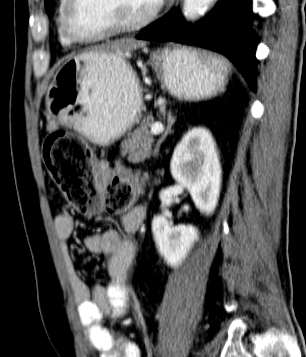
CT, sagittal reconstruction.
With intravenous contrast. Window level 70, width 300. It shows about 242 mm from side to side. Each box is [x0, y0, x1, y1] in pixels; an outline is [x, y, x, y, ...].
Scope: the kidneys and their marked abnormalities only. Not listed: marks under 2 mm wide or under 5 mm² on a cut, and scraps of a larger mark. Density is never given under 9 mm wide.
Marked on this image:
Left kidney tissue: in two parts, outline [157, 215, 165, 215, 170, 222, 170, 226, 173, 228, 184, 224, 193, 226, 197, 231, 196, 238, 189, 250, 182, 260, 175, 266, 167, 264, 157, 249, 152, 230, 153, 218] and outline [196, 127, 204, 127, 209, 131, 213, 137, 220, 162, 221, 180, 219, 199, 215, 209, 210, 214, 201, 212, 195, 206, 190, 193, 186, 190, 183, 185, 178, 184, 173, 179, 171, 172, 171, 160, 177, 144, 190, 129].
No focal abnormality is marked in the left kidney on this image.